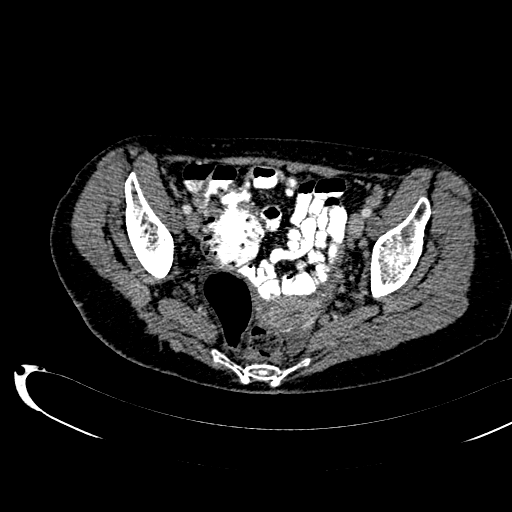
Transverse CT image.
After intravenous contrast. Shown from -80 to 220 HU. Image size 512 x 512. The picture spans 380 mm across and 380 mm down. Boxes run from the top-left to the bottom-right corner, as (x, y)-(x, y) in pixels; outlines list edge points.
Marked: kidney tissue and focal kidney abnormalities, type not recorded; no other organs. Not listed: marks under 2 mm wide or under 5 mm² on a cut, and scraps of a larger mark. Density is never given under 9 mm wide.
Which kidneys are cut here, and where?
This slice is about 15 cm below the level of the kidneys and shows no kidney.
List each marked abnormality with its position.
None.